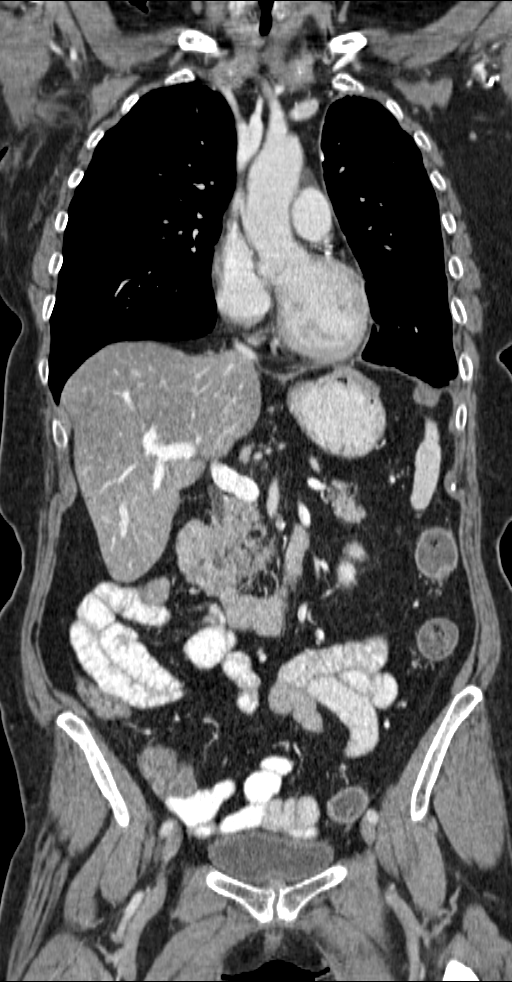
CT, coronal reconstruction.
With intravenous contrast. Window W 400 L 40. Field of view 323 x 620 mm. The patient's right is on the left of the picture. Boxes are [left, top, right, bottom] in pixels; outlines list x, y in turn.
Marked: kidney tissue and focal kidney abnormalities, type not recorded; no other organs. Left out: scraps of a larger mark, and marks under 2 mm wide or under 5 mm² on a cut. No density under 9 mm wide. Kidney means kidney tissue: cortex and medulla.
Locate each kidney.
The right kidney is not seen on this cut. Left kidney tissue: in two parts, outline [342, 561, 347, 561, 351, 564, 354, 571, 354, 578, 349, 583, 342, 582, 338, 577, 338, 568] and [345, 543, 365, 561].
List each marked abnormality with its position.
No focal abnormality is marked in the left kidney on this image.